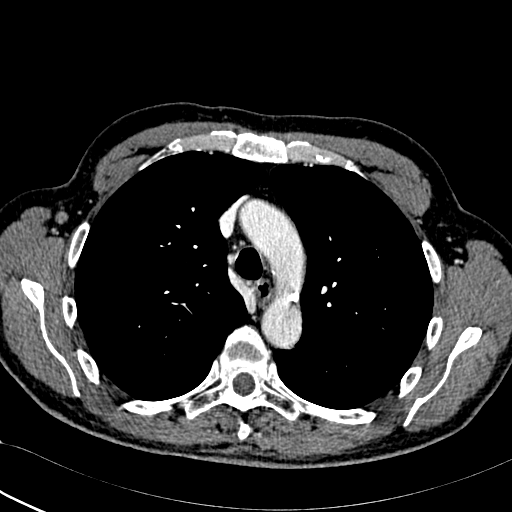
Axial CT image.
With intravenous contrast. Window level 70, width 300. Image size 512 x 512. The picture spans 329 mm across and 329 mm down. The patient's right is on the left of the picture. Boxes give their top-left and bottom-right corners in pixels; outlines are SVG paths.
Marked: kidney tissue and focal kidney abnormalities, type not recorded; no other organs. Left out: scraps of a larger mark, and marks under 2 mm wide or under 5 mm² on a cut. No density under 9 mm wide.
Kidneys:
This slice is roughly 19 cm above the level of the kidney and shows no kidney.